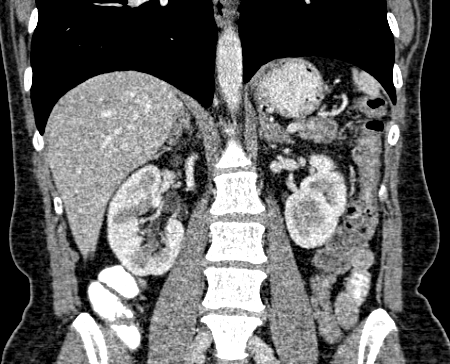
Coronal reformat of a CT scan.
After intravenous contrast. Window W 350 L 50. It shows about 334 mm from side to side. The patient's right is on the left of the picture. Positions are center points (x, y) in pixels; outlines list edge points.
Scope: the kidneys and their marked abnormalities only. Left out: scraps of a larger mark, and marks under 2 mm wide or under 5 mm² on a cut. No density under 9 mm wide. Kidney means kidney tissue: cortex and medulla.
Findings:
Right kidney tissue: outline (151, 166) (156, 167) (161, 172) (161, 184) (155, 192) (160, 199) (160, 203) (156, 206) (149, 204) (143, 212) (144, 221) (139, 227) (141, 231) (142, 242) (146, 243) (150, 239) (155, 239) (157, 242) (157, 249) (158, 251) (160, 249) (160, 242) (166, 227) (170, 219) (172, 218) (176, 218) (182, 225) (182, 241) (176, 259) (164, 273) (135, 274) (125, 267) (111, 249) (108, 231) (108, 211) (113, 196) (121, 188) (124, 182) (138, 170). Left kidney tissue: outline (312, 157) (326, 157) (330, 158) (333, 161) (334, 165) (328, 170) (334, 172) (341, 178) (345, 190) (345, 205) (343, 210) (339, 214) (337, 224) (332, 235) (321, 245) (306, 247) (300, 245) (292, 237) (286, 222) (286, 206) (289, 197) (300, 187) (305, 178) (319, 170) (316, 166) (310, 164).
No lesion is recorded in either kidney on this cut.